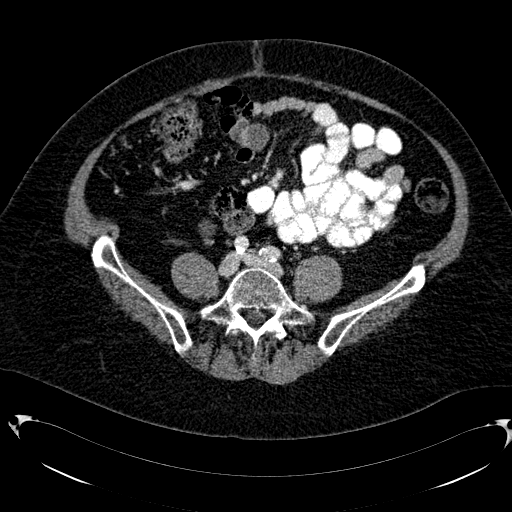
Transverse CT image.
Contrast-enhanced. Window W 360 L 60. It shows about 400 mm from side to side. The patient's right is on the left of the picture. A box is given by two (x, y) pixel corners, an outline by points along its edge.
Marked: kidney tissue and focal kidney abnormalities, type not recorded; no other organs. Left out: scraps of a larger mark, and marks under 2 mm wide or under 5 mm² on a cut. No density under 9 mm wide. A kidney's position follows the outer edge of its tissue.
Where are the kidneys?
No kidney is on this slice, which lies less than 3 cm below the level of the kidneys.
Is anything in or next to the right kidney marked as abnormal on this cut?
No.
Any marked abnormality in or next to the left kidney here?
No.